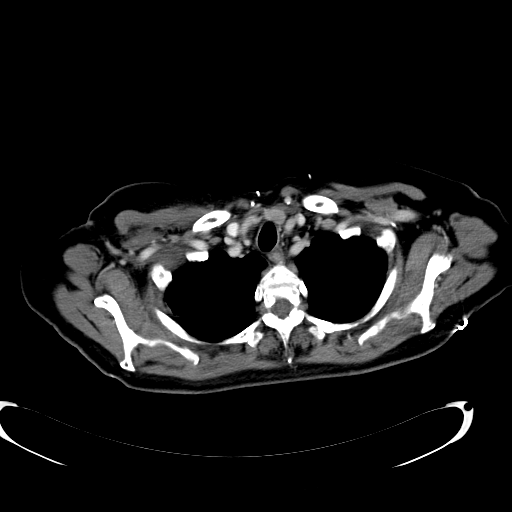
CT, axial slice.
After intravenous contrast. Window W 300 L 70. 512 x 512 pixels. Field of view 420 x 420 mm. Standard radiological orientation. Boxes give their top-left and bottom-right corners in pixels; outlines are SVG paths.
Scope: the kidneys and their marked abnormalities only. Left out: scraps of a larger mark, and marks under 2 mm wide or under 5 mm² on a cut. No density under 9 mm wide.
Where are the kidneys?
No kidney is on this slice, which lies roughly 23 cm above the level of the kidneys.
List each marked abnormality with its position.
None.